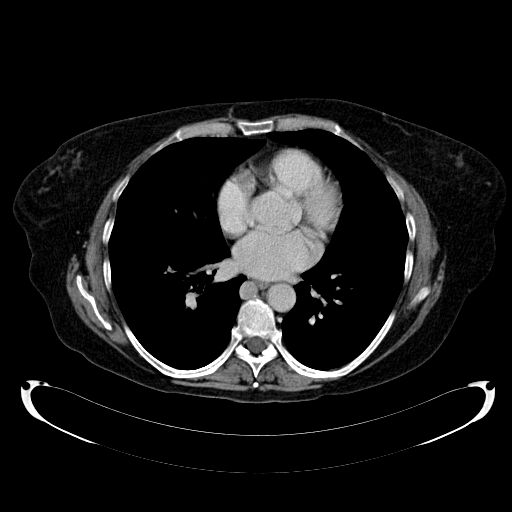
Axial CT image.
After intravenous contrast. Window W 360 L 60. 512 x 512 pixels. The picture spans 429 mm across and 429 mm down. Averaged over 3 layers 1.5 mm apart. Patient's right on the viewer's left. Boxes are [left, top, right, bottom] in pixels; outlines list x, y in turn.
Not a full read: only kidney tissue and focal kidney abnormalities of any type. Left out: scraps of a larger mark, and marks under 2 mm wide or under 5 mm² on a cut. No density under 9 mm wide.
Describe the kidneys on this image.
No kidney is on this slice, which lies about 10 cm above the level of the kidney.